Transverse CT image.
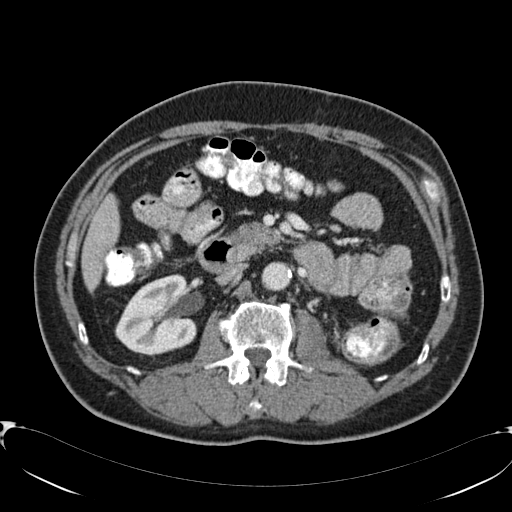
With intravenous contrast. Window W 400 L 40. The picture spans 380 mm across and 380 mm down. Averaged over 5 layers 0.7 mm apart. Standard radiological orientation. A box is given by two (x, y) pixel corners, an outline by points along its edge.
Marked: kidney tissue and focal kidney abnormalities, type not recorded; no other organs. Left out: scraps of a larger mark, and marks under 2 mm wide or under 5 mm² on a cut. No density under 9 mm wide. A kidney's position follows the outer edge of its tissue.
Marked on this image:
Right kidney tissue: (114, 273)-(197, 356); the slice crosses its mid portion. The left kidney is absent.
The right kidney shows no marked abnormality here.